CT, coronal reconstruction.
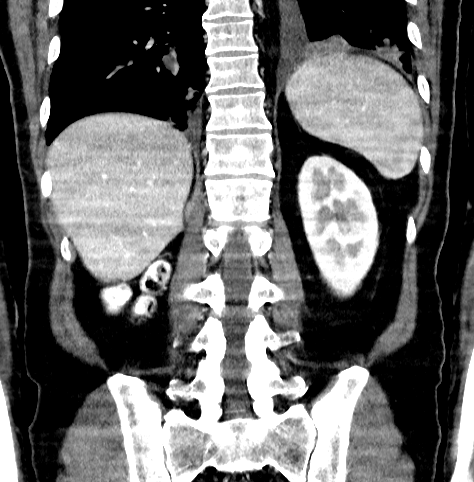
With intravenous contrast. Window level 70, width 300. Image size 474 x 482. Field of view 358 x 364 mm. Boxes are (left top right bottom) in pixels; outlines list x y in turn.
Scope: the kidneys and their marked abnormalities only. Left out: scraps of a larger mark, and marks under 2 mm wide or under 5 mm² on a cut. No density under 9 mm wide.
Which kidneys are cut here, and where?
No right kidney on this image. The left renal parenchyma is at (296 154 380 297).
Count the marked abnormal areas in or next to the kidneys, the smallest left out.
None.
The left kidney shows no marked focal abnormality here.